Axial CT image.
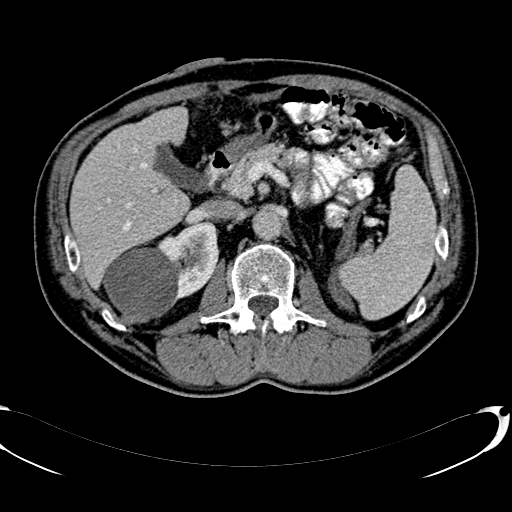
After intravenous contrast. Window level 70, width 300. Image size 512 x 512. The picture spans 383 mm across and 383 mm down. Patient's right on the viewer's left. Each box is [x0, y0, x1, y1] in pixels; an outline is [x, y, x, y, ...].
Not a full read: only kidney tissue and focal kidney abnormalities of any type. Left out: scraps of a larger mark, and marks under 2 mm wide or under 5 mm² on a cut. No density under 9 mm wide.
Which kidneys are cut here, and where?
Right kidney tissue: outline [195, 222, 213, 223, 215, 229, 217, 230, 217, 244, 219, 250, 217, 265, 215, 266, 213, 274, 201, 289, 196, 290, 194, 293, 185, 295, 182, 298, 179, 298, 178, 302, 168, 312, 168, 314, 164, 315, 162, 318, 158, 318, 157, 316, 166, 311, 172, 303, 176, 294, 177, 280, 180, 270, 184, 266, 184, 263, 182, 261, 181, 261, 180, 265, 177, 266, 173, 262, 171, 262, 159, 249, 160, 243, 168, 237, 177, 237, 184, 229, 192, 226], at the level of its upper third. No left kidney on this image.
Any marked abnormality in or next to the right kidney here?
Yes. 59 by 55 mm focal lesion of the right kidney, lateral part, outline [132, 246, 138, 249, 160, 249, 172, 262, 174, 262, 179, 267, 180, 273, 177, 281, 177, 290, 175, 298, 167, 311, 159, 316, 132, 317, 120, 311, 111, 302, 105, 286, 101, 282, 107, 266, 118, 255]; attenuation near 35 HU, hypodense to the adjacent parenchyma (135 HU).
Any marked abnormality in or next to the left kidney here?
No.